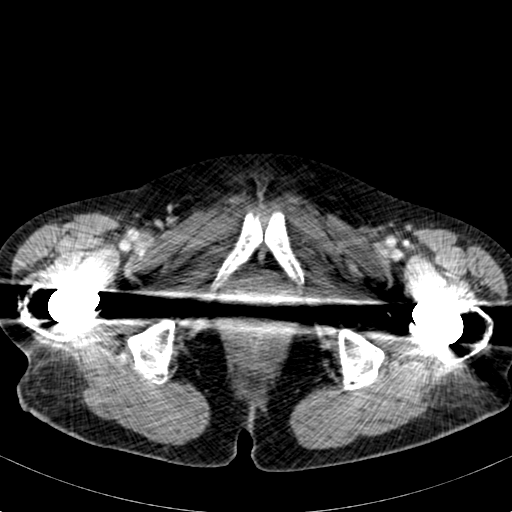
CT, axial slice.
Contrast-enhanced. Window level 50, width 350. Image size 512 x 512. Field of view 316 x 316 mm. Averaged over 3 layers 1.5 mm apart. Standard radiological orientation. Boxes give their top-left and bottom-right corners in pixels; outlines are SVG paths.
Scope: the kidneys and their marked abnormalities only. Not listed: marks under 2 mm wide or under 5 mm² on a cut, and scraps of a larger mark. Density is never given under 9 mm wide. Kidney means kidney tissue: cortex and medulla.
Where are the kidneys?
No kidney is on this slice, which lies about 21 cm below the level of the kidneys.
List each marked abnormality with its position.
None.